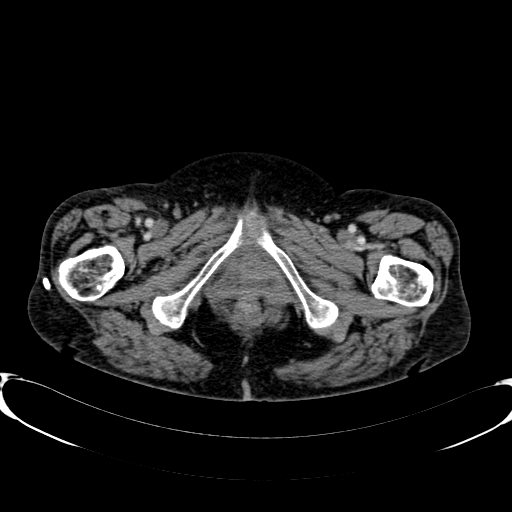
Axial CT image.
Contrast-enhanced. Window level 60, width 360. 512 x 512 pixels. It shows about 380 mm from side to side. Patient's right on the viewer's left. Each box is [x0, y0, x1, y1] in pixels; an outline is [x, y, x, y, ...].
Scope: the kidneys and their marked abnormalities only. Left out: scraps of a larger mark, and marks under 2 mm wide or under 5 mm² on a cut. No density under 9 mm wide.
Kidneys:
This slice is roughly 18 cm below the level of the kidney and shows no kidney.